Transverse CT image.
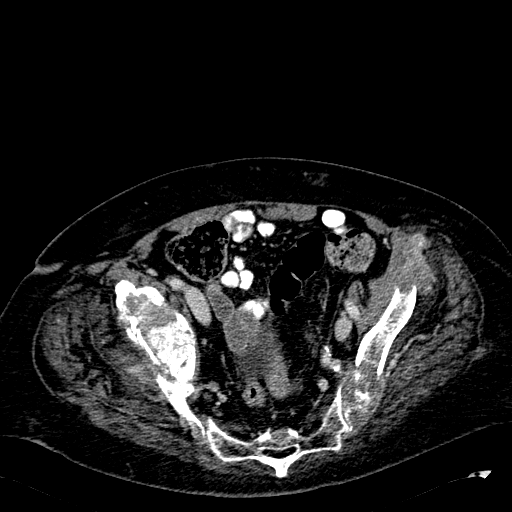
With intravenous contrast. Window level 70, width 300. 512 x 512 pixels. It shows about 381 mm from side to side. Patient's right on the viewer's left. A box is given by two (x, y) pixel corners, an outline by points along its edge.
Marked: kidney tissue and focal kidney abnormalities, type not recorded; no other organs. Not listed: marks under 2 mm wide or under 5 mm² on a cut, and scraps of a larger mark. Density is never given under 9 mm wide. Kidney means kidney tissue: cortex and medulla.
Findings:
No kidney is on this slice, which lies roughly 9 cm below the level of the kidneys.